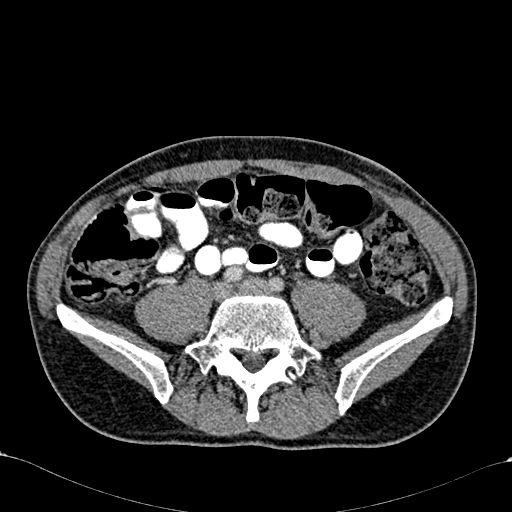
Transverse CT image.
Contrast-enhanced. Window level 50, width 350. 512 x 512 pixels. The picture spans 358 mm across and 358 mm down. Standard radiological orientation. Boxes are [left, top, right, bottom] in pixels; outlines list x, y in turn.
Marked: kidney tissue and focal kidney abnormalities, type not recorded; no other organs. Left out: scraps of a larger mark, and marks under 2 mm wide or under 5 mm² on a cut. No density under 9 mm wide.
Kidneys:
The slice lies below the level of the kidney, by about 3 cm; no kidney tissue is cut.